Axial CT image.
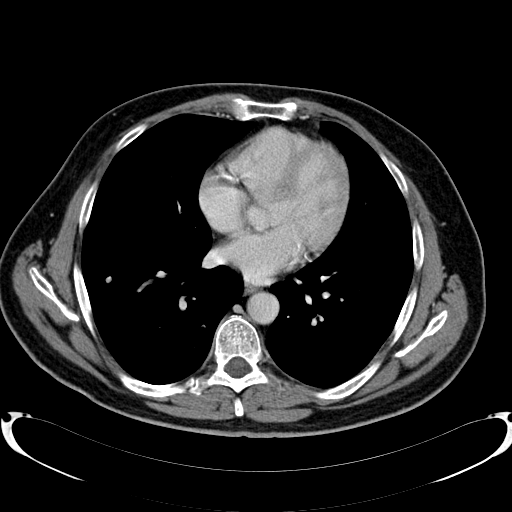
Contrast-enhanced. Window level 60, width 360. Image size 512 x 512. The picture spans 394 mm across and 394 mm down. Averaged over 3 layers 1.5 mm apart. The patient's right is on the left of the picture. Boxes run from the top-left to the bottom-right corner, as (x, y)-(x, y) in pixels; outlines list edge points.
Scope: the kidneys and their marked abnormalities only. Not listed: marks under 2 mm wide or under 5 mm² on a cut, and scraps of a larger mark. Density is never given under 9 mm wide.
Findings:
This slice is roughly 11 cm above the level of the kidneys and shows no kidney.